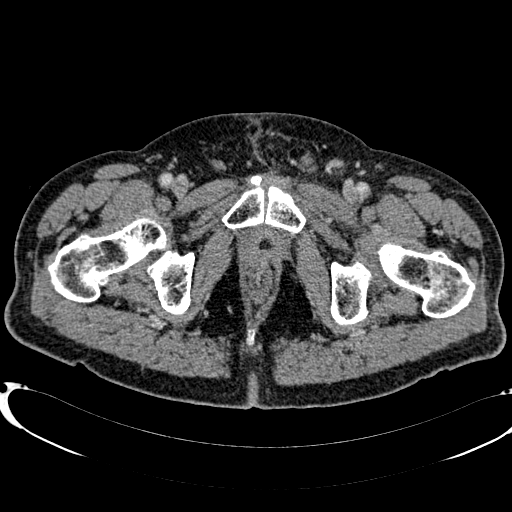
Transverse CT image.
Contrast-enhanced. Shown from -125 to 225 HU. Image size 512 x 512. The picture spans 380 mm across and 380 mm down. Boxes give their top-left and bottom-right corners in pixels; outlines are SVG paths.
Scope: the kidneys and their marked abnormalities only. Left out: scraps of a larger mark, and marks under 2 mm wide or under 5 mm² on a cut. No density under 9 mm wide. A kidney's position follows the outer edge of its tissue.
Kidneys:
The slice lies below the level of the kidney, by roughly 17 cm; no kidney tissue is cut.